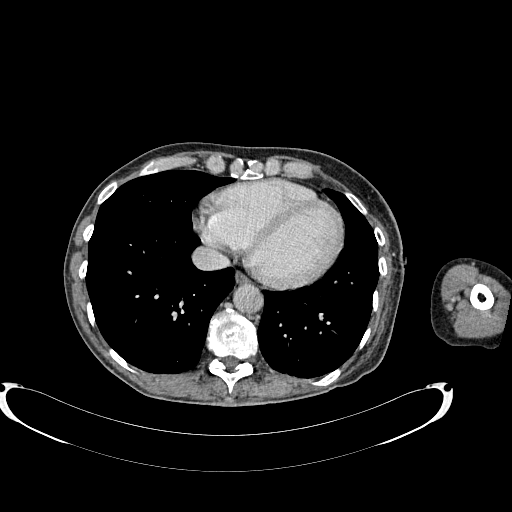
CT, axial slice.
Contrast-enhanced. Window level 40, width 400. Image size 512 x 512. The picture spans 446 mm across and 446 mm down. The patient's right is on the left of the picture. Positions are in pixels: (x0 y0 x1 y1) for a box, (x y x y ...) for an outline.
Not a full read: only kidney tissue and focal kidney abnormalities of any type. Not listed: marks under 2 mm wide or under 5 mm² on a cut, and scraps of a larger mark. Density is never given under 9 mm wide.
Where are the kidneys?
This slice is about 7 cm above the level of the kidneys and shows no kidney.
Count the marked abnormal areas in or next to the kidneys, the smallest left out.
None.